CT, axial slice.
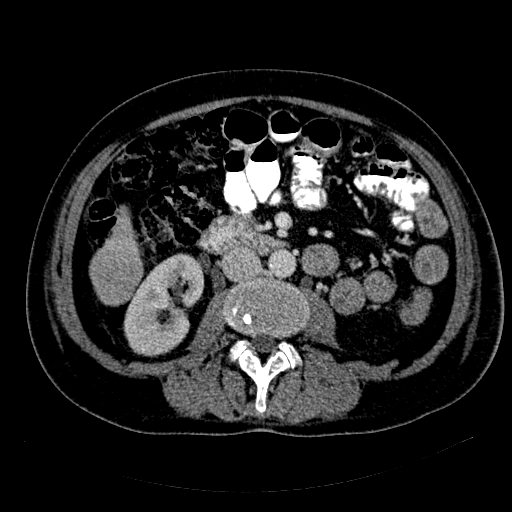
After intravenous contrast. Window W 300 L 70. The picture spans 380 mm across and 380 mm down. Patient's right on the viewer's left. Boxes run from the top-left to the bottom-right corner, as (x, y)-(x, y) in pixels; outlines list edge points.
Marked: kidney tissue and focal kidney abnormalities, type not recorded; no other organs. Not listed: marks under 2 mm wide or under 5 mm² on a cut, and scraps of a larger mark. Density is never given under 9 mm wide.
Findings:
Right kidney tissue: (121, 252)-(206, 357). No left kidney on this image.
The right kidney shows no marked abnormality here.